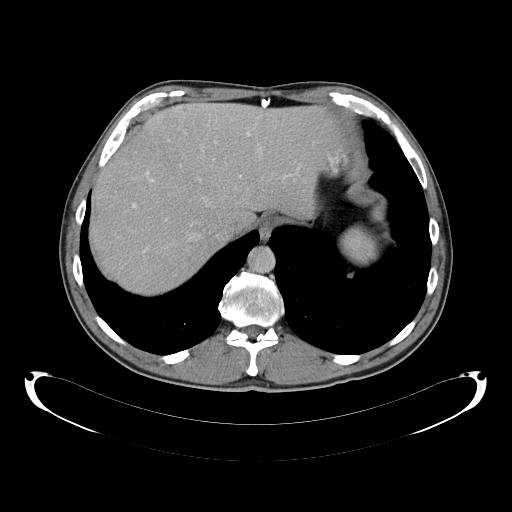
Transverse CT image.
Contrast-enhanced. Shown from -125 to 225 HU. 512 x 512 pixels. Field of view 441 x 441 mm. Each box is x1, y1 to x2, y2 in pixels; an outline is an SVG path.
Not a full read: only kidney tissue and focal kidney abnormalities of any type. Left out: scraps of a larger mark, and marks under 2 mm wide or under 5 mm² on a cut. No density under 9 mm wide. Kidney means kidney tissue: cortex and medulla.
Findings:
No kidney is on this slice, which lies about 4 cm above the level of the kidneys.